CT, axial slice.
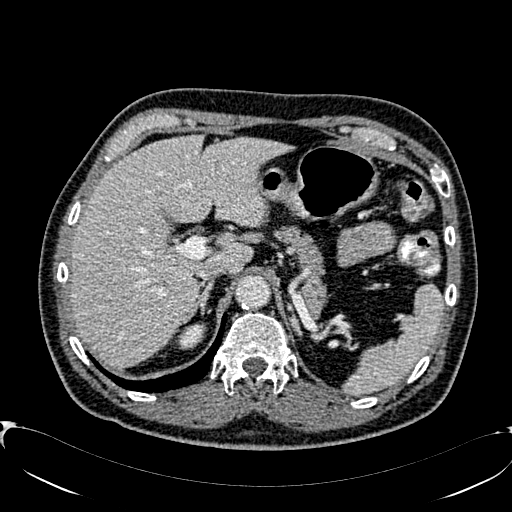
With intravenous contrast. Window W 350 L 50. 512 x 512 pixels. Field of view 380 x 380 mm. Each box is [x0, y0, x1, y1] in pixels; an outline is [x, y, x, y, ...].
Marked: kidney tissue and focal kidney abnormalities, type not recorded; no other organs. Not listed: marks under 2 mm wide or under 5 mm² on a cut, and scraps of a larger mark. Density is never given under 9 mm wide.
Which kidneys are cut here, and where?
Right kidney tissue: outline [199, 324, 202, 324, 205, 327, 205, 330, 202, 333, 201, 338, 197, 344, 189, 348, 182, 347, 180, 343, 182, 334, 191, 326], cut through its upper pole. No left kidney on this image.
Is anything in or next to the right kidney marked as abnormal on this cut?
No. No focal abnormality is recorded in the right kidney on this cut.
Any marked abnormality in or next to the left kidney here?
No.